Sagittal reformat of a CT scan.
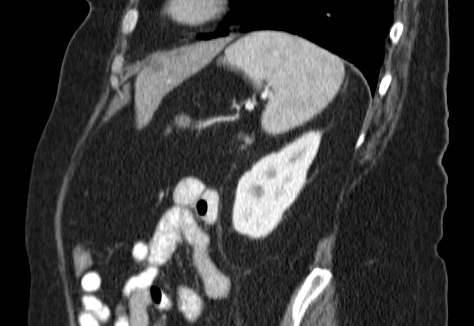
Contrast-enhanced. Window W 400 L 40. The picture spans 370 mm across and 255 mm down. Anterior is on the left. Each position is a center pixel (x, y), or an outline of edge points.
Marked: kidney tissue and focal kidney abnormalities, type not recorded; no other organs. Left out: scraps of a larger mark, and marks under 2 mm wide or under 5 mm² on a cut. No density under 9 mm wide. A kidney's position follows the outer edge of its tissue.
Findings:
Left kidney tissue: outline (310, 132) (320, 133) (321, 137) (319, 148) (315, 159) (307, 171) (305, 184) (291, 206) (285, 211) (279, 223) (269, 234) (262, 238) (250, 238) (247, 235) (239, 233) (234, 228) (233, 224) (233, 209) (239, 180) (244, 173) (246, 173) (261, 159) (280, 151) (295, 140) (298, 140) (302, 136).
No lesion is recorded in the left kidney on this cut.